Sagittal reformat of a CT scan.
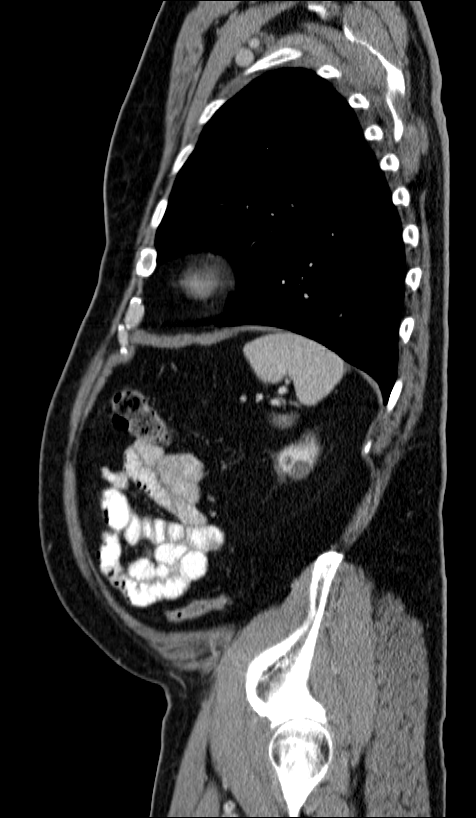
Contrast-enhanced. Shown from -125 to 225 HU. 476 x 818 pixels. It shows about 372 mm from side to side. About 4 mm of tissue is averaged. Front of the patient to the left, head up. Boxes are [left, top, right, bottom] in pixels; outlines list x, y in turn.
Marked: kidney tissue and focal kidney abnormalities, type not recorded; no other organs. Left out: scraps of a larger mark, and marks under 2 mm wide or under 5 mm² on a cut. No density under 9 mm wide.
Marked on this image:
Left kidney tissue: outline [310, 439, 314, 439, 318, 448, 317, 459, 314, 464, 310, 466, 306, 461, 295, 461, 290, 468, 288, 474, 281, 473, 280, 468, 278, 466, 278, 459, 280, 453, 288, 447, 295, 447, 297, 445, 305, 443].
Lesion of the left kidney, 7 x 4 mm, at [278, 473, 287, 483].
Lesion of the left kidney, 7 x 5 mm, at [283, 455, 292, 466].
17 x 15 mm lesion of the left kidney, at [288, 460, 311, 479]; average density 25 HU, hypodense to the adjacent parenchyma (110 HU).